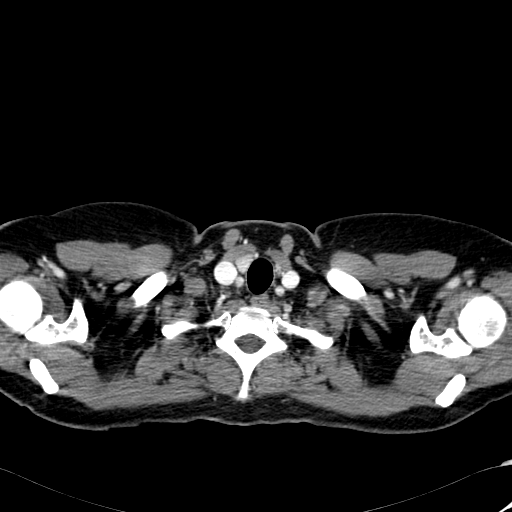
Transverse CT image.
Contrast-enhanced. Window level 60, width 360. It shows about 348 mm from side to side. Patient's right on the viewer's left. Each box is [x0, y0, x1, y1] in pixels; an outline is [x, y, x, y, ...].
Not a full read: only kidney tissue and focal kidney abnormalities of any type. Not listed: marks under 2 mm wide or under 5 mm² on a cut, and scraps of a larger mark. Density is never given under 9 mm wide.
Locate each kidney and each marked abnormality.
The slice lies above the level of the kidneys, by roughly 25 cm; no kidney tissue is cut.